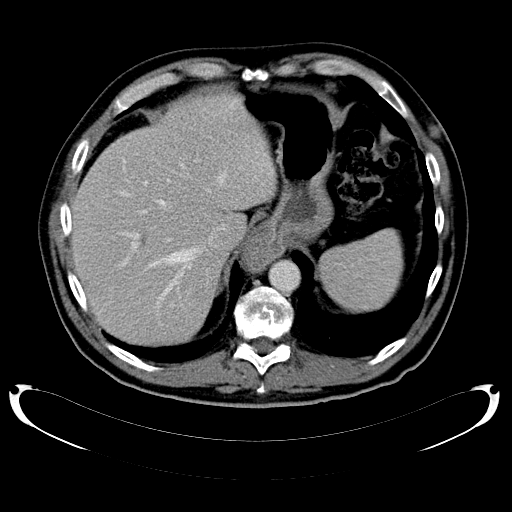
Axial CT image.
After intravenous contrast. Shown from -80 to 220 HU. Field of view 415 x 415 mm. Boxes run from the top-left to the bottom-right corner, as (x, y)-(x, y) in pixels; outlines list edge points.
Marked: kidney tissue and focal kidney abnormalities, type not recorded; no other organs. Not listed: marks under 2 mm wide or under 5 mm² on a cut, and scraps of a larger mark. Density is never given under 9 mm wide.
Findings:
This slice is roughly 4 cm above the level of the kidneys and shows no kidney.